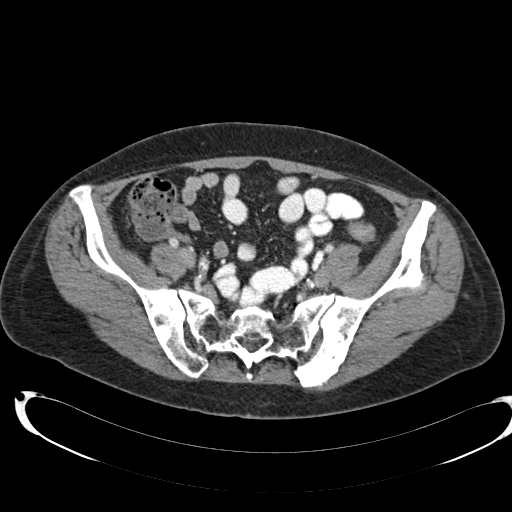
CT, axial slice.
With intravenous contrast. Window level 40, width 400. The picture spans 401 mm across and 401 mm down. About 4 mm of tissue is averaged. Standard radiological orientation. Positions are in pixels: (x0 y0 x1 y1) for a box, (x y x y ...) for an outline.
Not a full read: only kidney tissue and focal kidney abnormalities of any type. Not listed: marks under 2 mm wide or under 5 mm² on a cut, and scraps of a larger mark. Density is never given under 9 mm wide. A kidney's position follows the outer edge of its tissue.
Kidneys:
No kidney is on this slice, which lies about 5 cm below the level of the kidneys.